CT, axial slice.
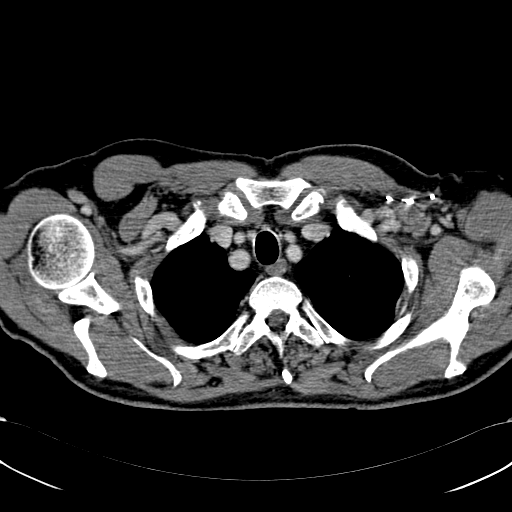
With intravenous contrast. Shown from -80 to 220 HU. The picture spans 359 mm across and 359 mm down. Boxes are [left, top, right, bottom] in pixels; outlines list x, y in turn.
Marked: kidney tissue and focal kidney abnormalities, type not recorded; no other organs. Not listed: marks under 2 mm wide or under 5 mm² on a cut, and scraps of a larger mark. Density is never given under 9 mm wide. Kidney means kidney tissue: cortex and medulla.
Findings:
This slice is roughly 26 cm above the level of the kidneys and shows no kidney.